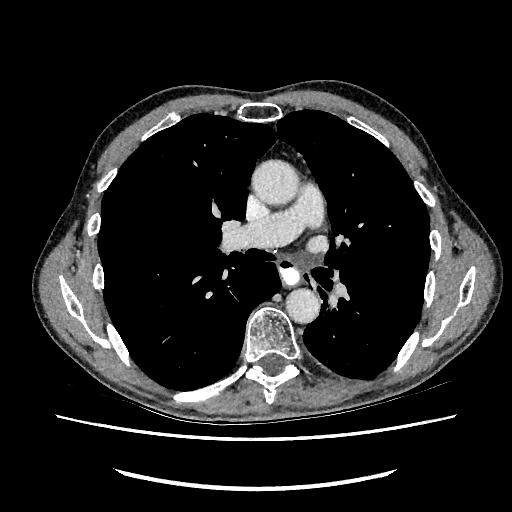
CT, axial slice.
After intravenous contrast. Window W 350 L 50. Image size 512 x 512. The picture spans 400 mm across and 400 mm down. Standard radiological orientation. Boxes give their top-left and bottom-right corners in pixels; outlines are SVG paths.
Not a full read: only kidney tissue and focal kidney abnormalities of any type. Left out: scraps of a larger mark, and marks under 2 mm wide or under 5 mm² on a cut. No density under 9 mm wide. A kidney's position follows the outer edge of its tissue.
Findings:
This slice is about 15 cm above the level of the kidneys and shows no kidney.